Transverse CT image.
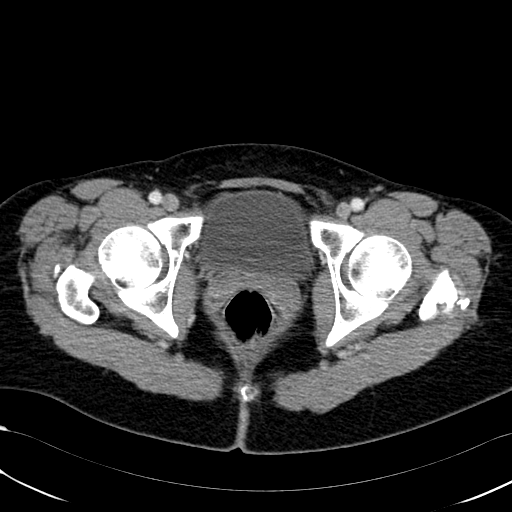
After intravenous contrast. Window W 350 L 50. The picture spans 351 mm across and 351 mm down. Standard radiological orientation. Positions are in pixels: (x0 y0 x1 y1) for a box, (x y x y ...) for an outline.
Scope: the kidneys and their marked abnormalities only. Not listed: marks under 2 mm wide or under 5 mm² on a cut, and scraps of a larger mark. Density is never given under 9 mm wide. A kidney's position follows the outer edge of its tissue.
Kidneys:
No kidney is on this slice, which lies roughly 18 cm below the level of the kidneys.